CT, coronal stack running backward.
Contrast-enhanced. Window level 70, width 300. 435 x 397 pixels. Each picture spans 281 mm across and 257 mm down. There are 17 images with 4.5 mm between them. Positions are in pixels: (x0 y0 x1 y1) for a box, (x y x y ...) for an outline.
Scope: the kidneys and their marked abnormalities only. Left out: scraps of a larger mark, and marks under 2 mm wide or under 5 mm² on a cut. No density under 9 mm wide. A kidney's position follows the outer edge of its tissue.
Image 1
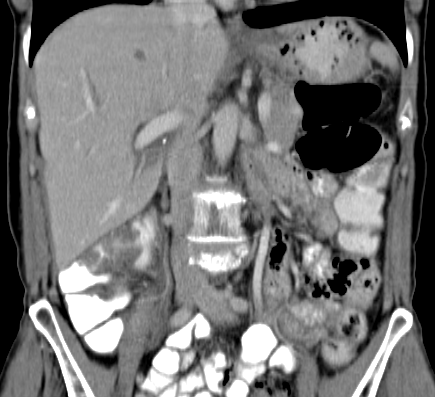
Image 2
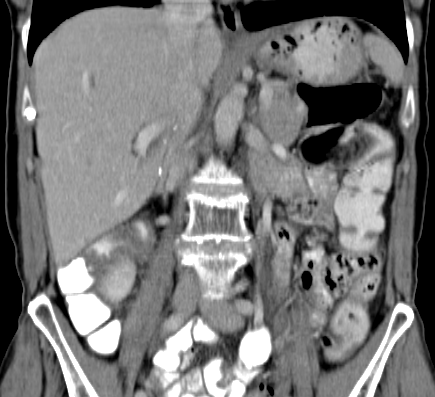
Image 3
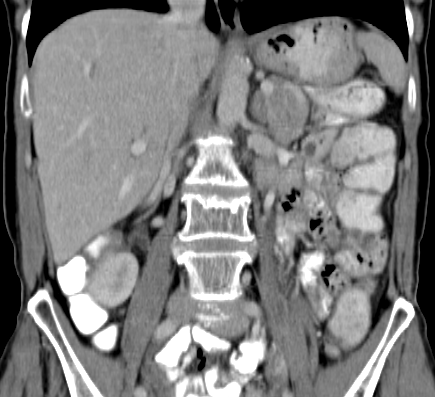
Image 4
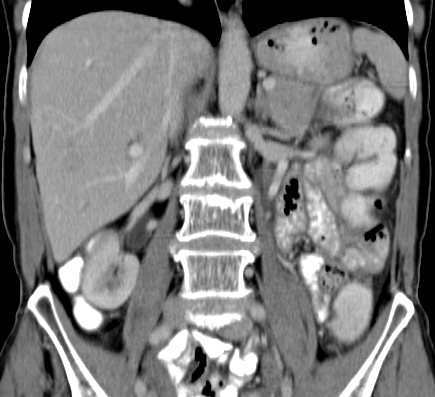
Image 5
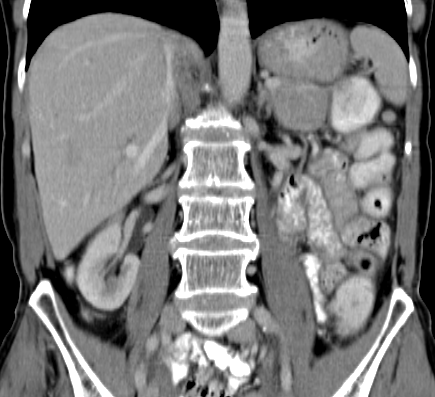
Right kidney: first seen on image 2. On image 4, right kidney (81 229 141 313). No focal abnormality is marked on images 1 to 5.
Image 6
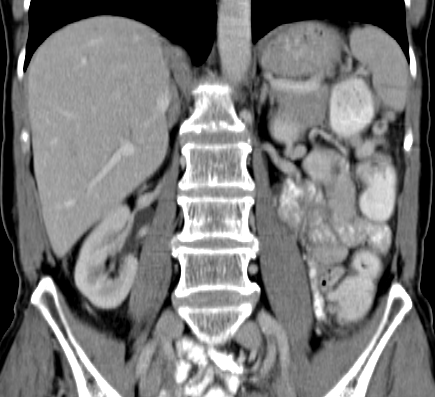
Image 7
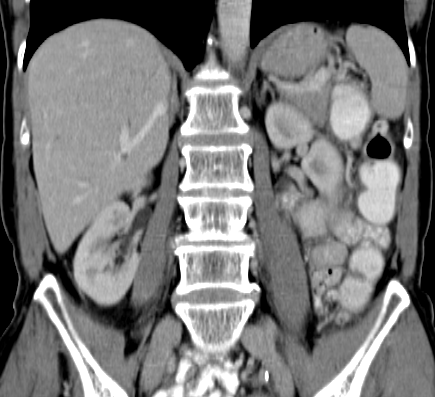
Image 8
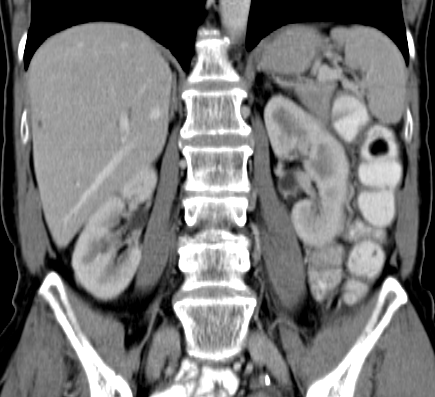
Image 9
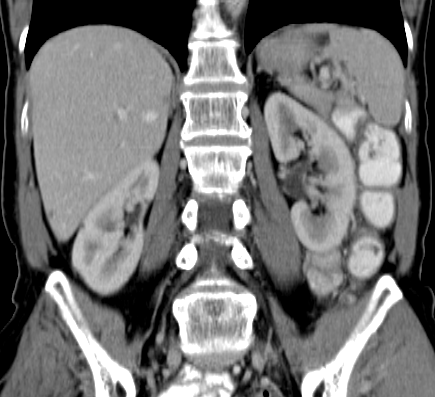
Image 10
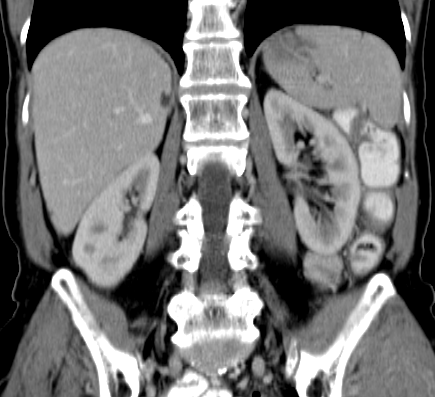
The left kidney comes into view on image 6. On image 8, right kidney (70 163 159 303) and left kidney (262 95 352 251).
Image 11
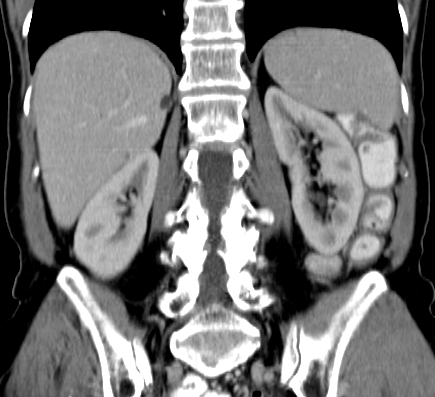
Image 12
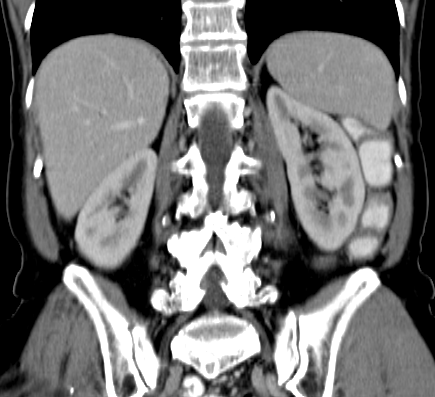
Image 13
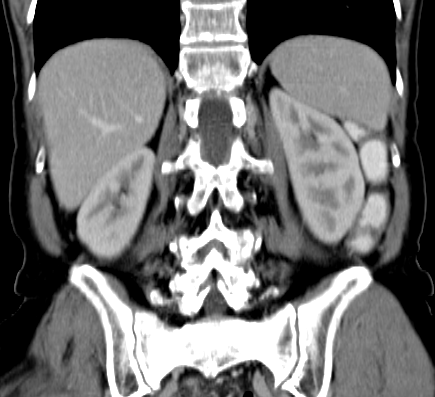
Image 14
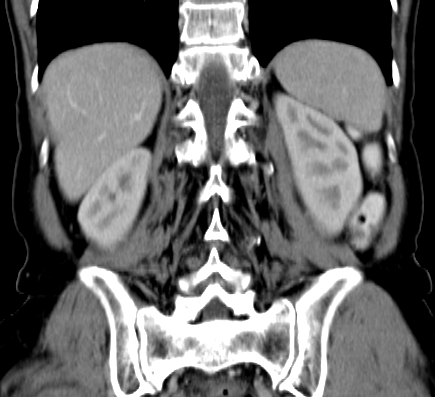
On image 14, right kidney (76 144 153 248) and left kidney (273 94 364 239). No focal abnormality is marked on images 11 to 14.
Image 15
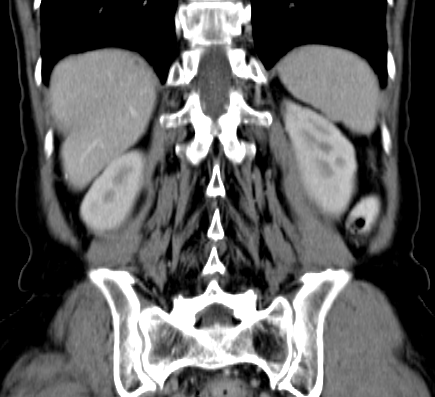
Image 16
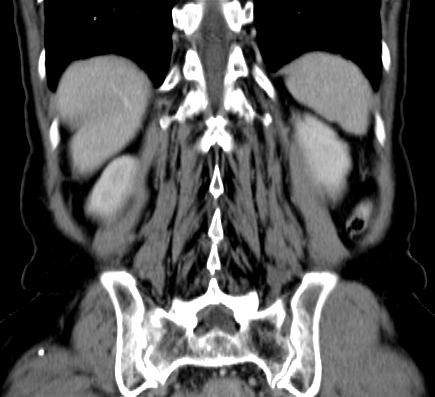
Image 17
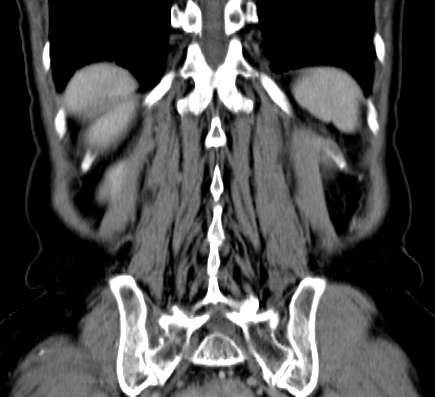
Image 17: right kidney (97 163 124 201) and left kidney (310 135 331 153). No focal abnormality is marked on images 15 to 17. Left kidney: last seen on image 17. The right kidney ends on image 17.
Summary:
Right kidney: about 12 cm long, about 120 mL of kidney tissue.
The left kidney measures about 11.5 cm from pole to pole (tissue volume about 130 mL), with no marked focal abnormalities.